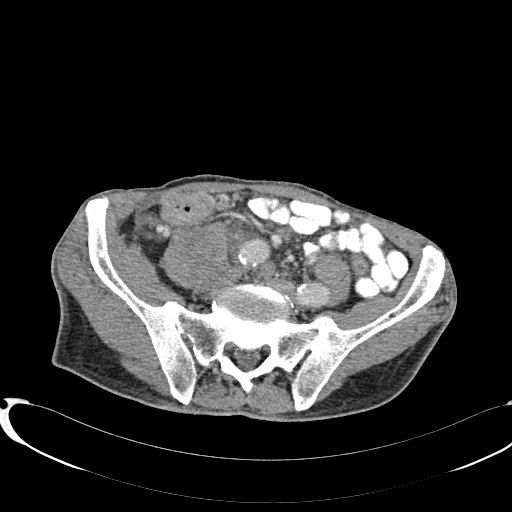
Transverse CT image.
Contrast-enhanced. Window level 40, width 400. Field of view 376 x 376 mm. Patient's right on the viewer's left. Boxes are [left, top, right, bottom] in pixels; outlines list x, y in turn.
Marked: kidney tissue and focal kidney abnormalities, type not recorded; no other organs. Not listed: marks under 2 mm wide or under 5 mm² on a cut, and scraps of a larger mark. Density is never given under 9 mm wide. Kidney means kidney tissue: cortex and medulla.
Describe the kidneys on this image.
No kidney is on this slice, which lies about 9 cm below the level of the kidneys.